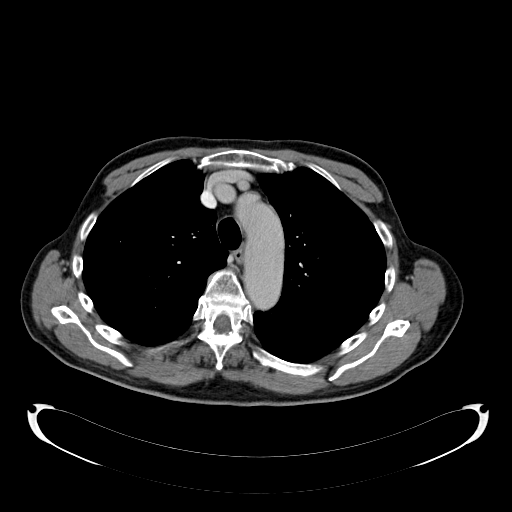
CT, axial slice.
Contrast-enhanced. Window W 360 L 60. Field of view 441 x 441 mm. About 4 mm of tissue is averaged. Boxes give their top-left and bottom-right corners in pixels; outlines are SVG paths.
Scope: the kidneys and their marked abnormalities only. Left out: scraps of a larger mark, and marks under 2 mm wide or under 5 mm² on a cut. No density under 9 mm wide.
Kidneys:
This slice is about 19 cm above the level of the kidneys and shows no kidney.